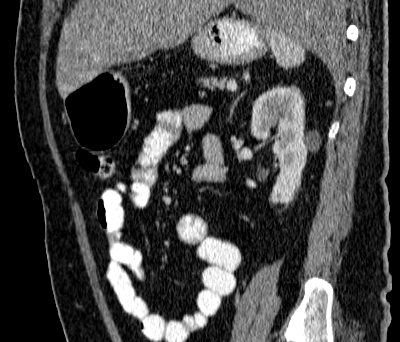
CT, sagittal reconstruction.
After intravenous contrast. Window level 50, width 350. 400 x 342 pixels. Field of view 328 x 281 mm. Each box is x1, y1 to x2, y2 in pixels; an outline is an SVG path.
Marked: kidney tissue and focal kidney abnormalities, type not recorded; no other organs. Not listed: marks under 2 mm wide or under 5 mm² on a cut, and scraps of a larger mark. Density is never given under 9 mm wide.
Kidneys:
Left kidney tissue: outline M275 86H286L288 88L294 87L301 93L304 100V130L307 132L304 137L303 143L312 153L307 155V161L302 173L301 185L298 188L295 197L289 205H272L269 201L276 178L280 172V162L274 154V144L278 139L276 137V128L275 126L270 132V136L268 139L262 140L253 137L251 130L253 104L258 99V97Z.
The left kidney has a focal abnormality of 18 mm, posterior part, at x1=302 y1=131 x2=323 y2=155; average density 20 HU, lower than the kidney tissue beside it (about 130 HU).